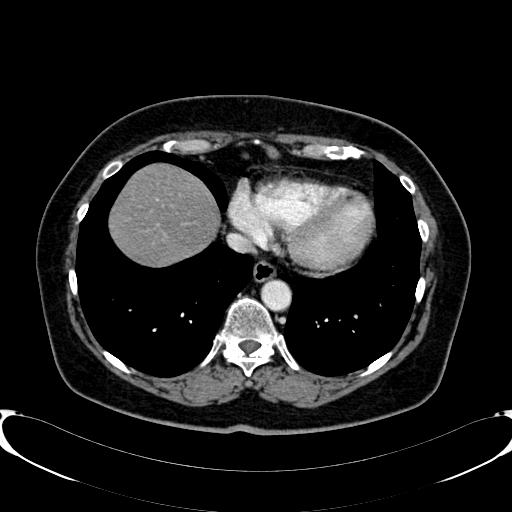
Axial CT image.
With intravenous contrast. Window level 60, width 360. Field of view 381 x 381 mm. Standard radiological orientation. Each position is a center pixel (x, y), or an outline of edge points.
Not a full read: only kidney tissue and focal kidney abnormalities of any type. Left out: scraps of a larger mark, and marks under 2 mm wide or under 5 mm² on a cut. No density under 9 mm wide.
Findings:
No kidney is on this slice, which lies roughly 7 cm above the level of the kidneys.